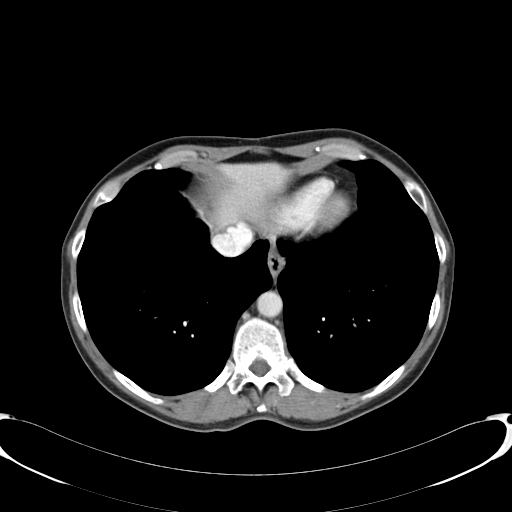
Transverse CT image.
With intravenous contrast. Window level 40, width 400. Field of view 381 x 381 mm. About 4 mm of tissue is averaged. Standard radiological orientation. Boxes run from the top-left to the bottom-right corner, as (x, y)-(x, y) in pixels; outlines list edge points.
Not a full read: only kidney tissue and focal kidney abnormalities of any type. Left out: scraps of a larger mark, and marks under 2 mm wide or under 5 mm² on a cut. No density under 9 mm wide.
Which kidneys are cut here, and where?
The slice lies above the level of the kidneys, by about 4 cm; no kidney tissue is cut.
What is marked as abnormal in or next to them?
None.